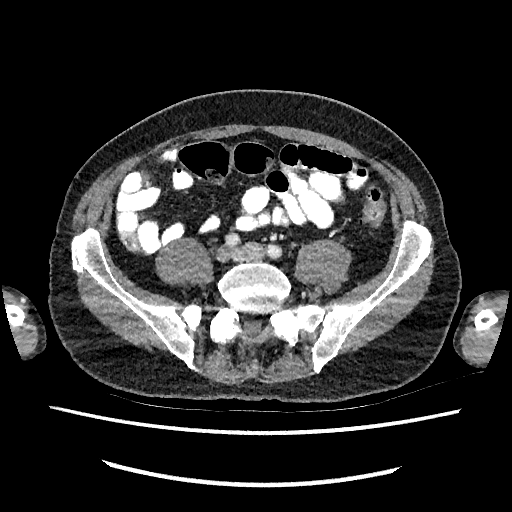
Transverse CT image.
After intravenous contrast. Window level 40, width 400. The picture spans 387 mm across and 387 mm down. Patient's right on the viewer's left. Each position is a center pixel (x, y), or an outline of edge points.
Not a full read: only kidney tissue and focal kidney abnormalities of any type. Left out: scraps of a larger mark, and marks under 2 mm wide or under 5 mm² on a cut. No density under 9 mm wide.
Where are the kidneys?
The slice lies below the level of the kidney, by about 7 cm; no kidney tissue is cut.
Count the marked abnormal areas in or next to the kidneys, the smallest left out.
None.